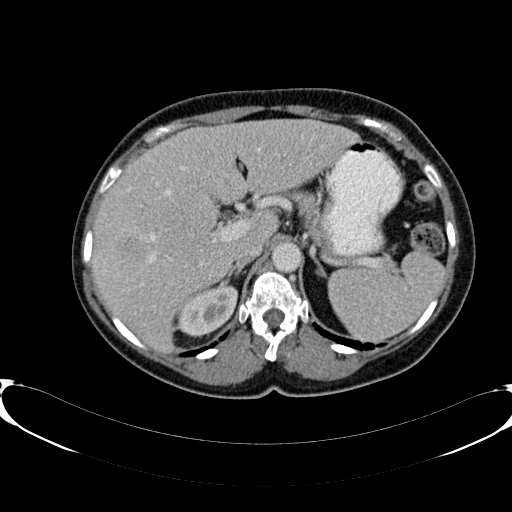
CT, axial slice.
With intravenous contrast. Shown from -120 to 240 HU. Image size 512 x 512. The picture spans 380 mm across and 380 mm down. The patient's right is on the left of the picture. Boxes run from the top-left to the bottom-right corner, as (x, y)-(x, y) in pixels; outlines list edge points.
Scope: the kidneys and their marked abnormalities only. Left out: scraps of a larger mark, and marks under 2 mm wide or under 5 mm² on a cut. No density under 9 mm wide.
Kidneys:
The right renal parenchyma is at (177, 284)-(239, 337), cut through its upper third. This cut lies at the very end of the left kidney.
No focal abnormality is marked in the right kidney on this image.